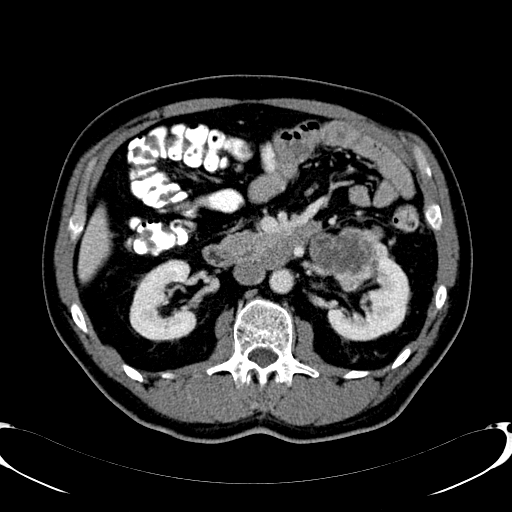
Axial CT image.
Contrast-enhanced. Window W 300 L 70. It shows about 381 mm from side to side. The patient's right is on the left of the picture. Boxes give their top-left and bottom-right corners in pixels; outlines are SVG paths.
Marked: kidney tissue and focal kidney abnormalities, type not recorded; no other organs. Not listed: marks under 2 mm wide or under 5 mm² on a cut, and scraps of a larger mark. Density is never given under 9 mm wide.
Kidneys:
Right kidney tissue: outline M171 260H178L187 263L189 266L190 265V272L188 274L187 279L184 282H173L172 284L167 286V288L164 291L165 300L156 307L158 313L162 317H170L173 314L180 312L184 308L194 314L196 321L195 328L188 335L182 336L179 339L151 340L147 337L140 335L132 327L130 323V310L133 305L134 296L136 295L138 286L140 285V282L144 279L145 275L150 273L156 267Z, at the level of its middle third. Left kidney tissue: outline M386 255L404 271L409 282V299L407 304V310L402 322L393 331L370 340H351L343 337L332 327L328 320L327 312L329 309H343L349 317H351L354 314H366L368 311L367 293L369 290L375 289L379 285L374 274L378 270L379 263L383 261Z, at the level of its middle third.
59 by 51 mm focal lesion of the left kidney, anteromedial part, outline M347 227H354L361 230H369L376 227L382 228L383 236L380 240V242L386 247V257L383 262L379 264L378 271L374 276L364 281L359 287L354 290H344L334 277L323 276L318 274L313 267L309 252L310 241L315 233L323 231L338 236L341 231Z; average density 65 HU, hypodense to the adjacent parenchyma (145 HU).
No focal lesion is recorded in the right kidney on this cut.